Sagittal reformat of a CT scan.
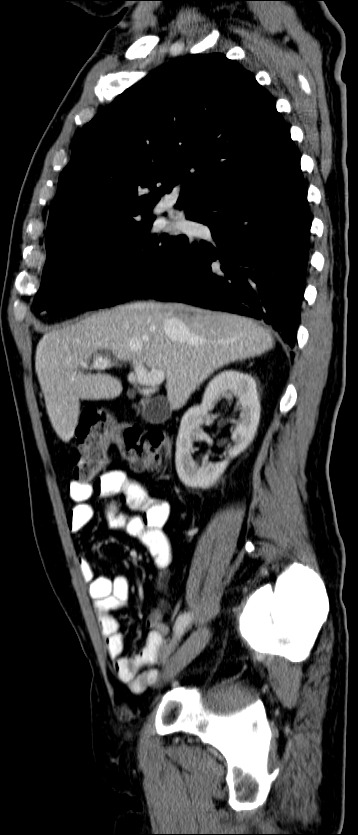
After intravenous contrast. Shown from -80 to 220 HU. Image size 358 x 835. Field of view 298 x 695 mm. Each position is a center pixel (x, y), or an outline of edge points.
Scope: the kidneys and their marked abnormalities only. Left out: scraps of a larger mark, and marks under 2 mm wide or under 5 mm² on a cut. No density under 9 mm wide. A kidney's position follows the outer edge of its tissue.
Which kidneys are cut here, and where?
Right kidney tissue: outline (227, 370) (239, 371) (246, 374) (252, 377) (256, 384) (260, 400) (261, 414) (255, 438) (247, 449) (234, 458) (230, 458) (229, 451) (234, 446) (231, 436) (239, 419) (241, 406) (237, 397) (223, 396) (218, 398) (215, 401) (213, 408) (207, 415) (202, 428) (196, 433) (192, 439) (191, 454) (197, 462) (197, 465) (200, 465) (202, 463) (216, 463) (224, 460) (229, 460) (229, 465) (210, 487) (204, 489) (190, 488) (181, 481) (177, 474) (177, 469) (175, 465) (177, 435) (185, 413) (191, 406) (200, 403) (203, 394) (212, 378) (221, 372).
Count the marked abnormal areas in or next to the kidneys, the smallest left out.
None.
The right kidney shows no marked abnormality here.